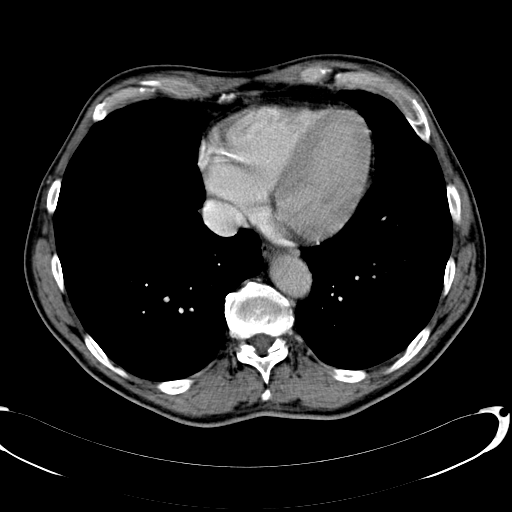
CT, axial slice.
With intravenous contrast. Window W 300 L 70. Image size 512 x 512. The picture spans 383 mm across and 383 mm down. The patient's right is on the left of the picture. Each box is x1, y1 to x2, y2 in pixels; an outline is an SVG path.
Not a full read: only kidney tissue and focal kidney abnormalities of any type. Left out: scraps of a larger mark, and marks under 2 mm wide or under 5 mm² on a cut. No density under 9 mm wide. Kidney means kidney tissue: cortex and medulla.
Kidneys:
No kidney is on this slice, which lies roughly 7 cm above the level of the kidneys.